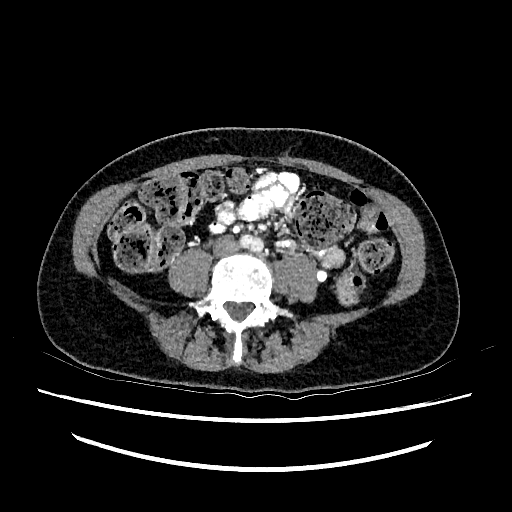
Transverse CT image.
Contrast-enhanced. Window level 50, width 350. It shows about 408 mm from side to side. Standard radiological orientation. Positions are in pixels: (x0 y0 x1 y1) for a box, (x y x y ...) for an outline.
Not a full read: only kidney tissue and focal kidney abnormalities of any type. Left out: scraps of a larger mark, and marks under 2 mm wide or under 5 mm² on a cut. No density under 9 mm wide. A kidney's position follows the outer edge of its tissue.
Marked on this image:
This slice is less than 3 cm below the level of the kidneys and shows no kidney.